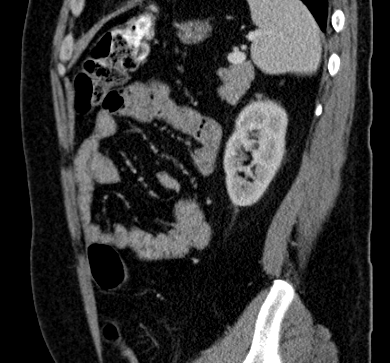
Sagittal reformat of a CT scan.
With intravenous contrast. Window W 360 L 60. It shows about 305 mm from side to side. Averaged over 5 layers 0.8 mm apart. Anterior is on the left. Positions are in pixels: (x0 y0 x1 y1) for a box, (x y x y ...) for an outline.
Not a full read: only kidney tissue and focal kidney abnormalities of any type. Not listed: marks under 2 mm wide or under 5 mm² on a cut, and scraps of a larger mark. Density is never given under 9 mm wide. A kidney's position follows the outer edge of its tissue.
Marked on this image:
Left kidney tissue: outline (261 100 269 100 277 103 284 109 287 115 287 128 283 160 276 175 269 184 263 196 254 205 236 206 232 203 227 190 226 174 224 169 224 150 227 142 235 130 237 118 242 110 252 102).
No abnormality is recorded in the left kidney on this cut.